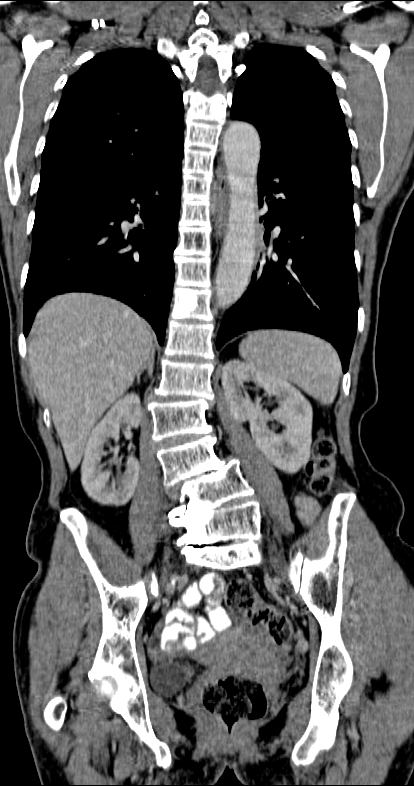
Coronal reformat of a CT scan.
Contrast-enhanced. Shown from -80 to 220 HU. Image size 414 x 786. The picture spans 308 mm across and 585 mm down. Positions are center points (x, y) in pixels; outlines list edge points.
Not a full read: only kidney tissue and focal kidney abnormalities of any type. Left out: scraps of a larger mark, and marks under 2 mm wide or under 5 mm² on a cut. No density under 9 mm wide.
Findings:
Right kidney tissue: outline (128, 393) (135, 393) (140, 398) (141, 424) (139, 427) (132, 427) (128, 423) (123, 423) (119, 429) (119, 439) (108, 439) (105, 441) (103, 450) (110, 452) (103, 457) (101, 462) (110, 468) (113, 475) (110, 478) (112, 480) (120, 480) (123, 477) (126, 468) (126, 458) (137, 458) (140, 462) (138, 484) (132, 498) (123, 506) (103, 506) (90, 498) (83, 491) (81, 472) (86, 443) (92, 430) (97, 423) (113, 405). Left kidney tissue: outline (231, 360) (244, 361) (250, 365) (264, 369) (273, 375) (276, 375) (292, 383) (299, 389) (300, 392) (306, 397) (313, 407) (311, 456) (295, 474) (290, 476) (279, 470) (256, 447) (253, 436) (250, 431) (249, 423) (247, 421) (245, 421) (243, 423) (236, 423) (234, 421) (234, 418) (231, 415) (229, 409) (221, 379) (221, 375) (224, 370) (224, 365).
No focal lesion is recorded in either kidney on this cut.